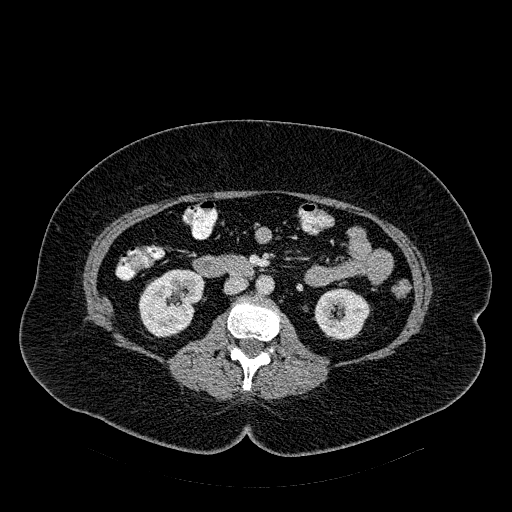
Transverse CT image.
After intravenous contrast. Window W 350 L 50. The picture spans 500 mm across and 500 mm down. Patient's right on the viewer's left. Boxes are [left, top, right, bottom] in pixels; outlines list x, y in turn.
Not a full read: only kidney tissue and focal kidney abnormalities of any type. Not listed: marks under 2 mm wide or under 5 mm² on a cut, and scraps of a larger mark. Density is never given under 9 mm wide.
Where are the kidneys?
Right kidney tissue: [138, 268, 206, 338]. Left kidney [313, 287, 371, 340], at the level of its lower pole.
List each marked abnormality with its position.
No focal abnormality is marked in either kidney on this image.